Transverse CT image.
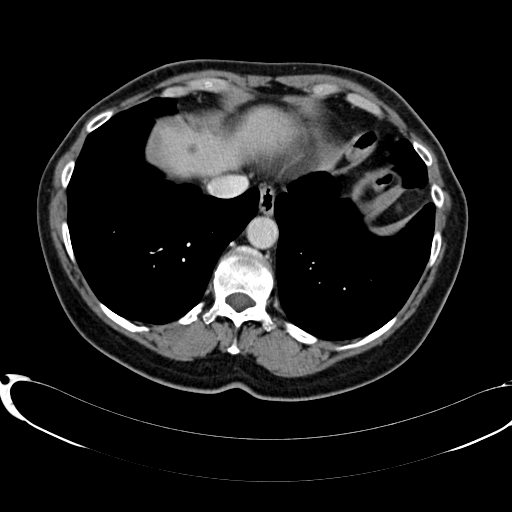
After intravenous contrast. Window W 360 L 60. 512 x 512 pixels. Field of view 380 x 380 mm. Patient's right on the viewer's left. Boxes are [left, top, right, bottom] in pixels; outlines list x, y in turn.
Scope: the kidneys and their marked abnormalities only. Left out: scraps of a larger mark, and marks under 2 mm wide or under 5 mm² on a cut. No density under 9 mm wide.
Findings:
No kidney is on this slice, which lies roughly 6 cm above the level of the kidneys.